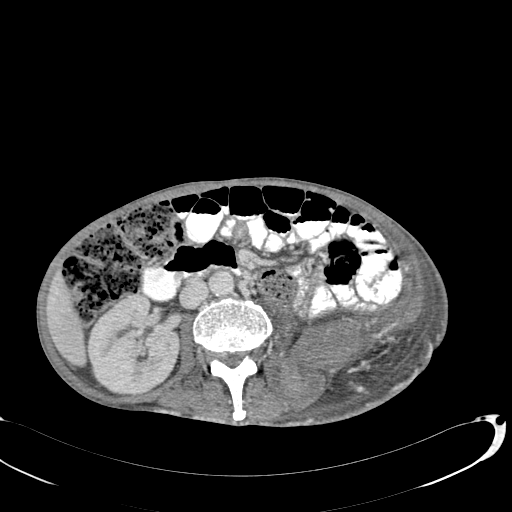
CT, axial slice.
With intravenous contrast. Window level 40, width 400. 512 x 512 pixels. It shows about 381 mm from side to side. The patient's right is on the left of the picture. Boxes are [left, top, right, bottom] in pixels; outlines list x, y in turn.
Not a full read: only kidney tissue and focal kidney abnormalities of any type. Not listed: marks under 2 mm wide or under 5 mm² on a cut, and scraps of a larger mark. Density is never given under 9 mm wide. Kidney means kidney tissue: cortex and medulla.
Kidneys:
Right kidney tissue: outline [131, 295, 145, 297, 149, 300, 151, 304, 146, 318, 142, 321, 140, 326, 130, 325, 118, 334, 118, 336, 121, 338, 128, 332, 137, 332, 140, 339, 136, 358, 141, 362, 144, 361, 149, 356, 149, 352, 157, 337, 166, 331, 174, 331, 176, 333, 179, 347, 174, 367, 169, 376, 162, 382, 155, 387, 140, 394, 119, 394, 113, 392, 99, 381, 91, 364, 88, 349, 90, 336, 96, 323, 118, 303], cut through its middle third. The left renal fossa holds no kidney.
No focal abnormality is recorded in the right kidney on this cut.